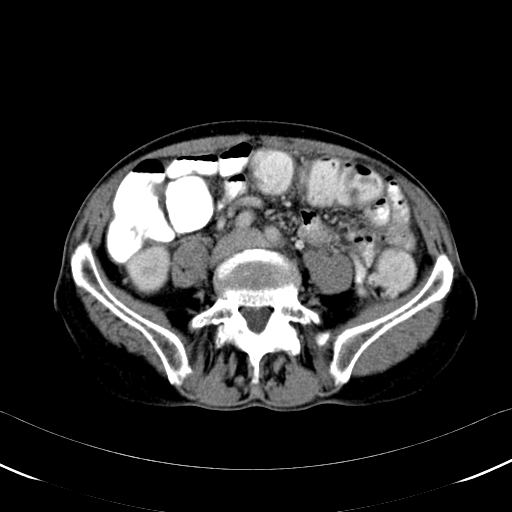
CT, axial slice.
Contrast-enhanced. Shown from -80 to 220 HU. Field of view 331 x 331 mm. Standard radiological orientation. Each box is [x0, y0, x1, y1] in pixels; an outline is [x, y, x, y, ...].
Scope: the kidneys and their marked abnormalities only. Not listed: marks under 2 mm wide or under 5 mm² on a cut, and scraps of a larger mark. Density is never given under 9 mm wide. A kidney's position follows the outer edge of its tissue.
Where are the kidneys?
Right kidney tissue: outline [155, 247, 164, 247, 169, 252, 170, 266, 169, 272, 167, 273, 167, 280, 158, 291, 141, 291, 130, 282, 130, 279, 128, 278, 128, 265, 138, 255, 143, 254, 148, 249, 154, 249]; the slice crosses its lower pole. The left kidney is not seen on this cut.
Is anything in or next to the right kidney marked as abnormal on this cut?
No. The right kidney shows no marked focal lesion here.
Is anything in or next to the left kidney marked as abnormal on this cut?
No.